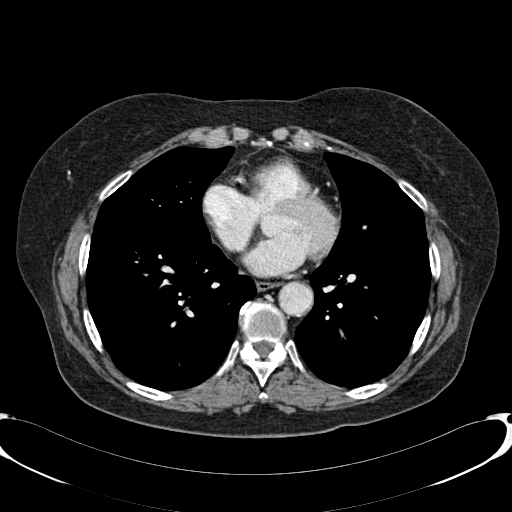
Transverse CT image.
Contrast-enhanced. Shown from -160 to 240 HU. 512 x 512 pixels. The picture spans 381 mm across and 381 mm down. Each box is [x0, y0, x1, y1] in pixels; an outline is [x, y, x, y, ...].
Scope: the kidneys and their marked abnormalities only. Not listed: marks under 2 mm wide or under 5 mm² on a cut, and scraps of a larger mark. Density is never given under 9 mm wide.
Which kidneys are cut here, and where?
This slice is about 9 cm above the level of the kidney and shows no kidney.
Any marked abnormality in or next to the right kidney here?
No.
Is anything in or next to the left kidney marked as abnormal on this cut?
No.